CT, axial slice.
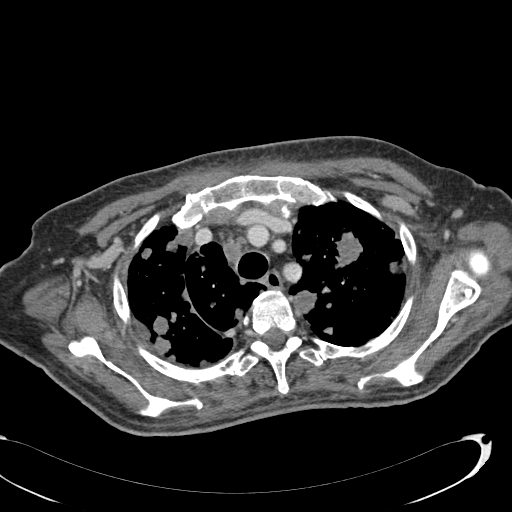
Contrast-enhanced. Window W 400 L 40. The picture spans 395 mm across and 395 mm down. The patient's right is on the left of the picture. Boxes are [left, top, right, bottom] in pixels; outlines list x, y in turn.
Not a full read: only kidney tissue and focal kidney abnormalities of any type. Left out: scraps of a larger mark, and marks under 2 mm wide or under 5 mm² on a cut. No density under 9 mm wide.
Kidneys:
The slice lies above the level of the kidneys, by roughly 21 cm; no kidney tissue is cut.